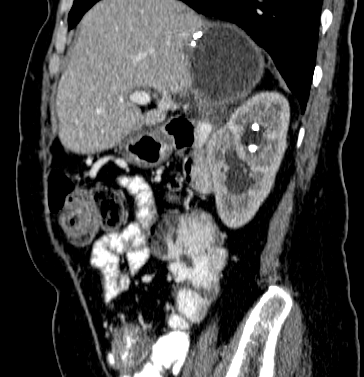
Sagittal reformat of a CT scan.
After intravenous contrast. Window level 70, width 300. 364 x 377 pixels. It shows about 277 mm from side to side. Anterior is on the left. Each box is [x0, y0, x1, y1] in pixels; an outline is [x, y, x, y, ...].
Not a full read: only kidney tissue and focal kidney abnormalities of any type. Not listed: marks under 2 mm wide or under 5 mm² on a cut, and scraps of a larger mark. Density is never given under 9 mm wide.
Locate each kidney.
Right kidney tissue: [204, 89, 292, 229].
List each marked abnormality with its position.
The right kidney shows no marked focal lesion here.